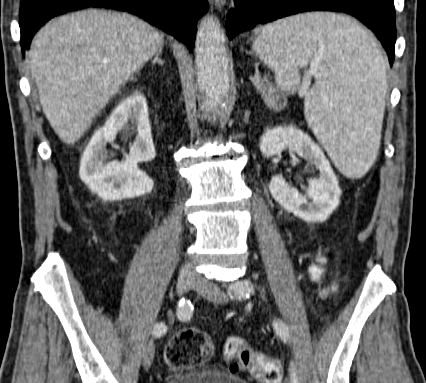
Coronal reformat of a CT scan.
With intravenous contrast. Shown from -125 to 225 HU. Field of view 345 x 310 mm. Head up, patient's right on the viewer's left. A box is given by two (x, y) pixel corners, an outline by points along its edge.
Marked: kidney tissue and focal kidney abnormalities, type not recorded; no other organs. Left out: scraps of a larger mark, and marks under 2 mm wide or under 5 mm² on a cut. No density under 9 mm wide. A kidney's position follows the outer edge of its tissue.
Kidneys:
The right renal parenchyma is at (77, 91)-(158, 202). Left kidney (257, 124)-(343, 226).
| Finding and side | Description | Size on this cut | Attenuation | Position |
|---|---|---|---|---|
| abnormality, left kidney | lower third | 6 x 6 mm | - | (299, 203)-(309, 212) |